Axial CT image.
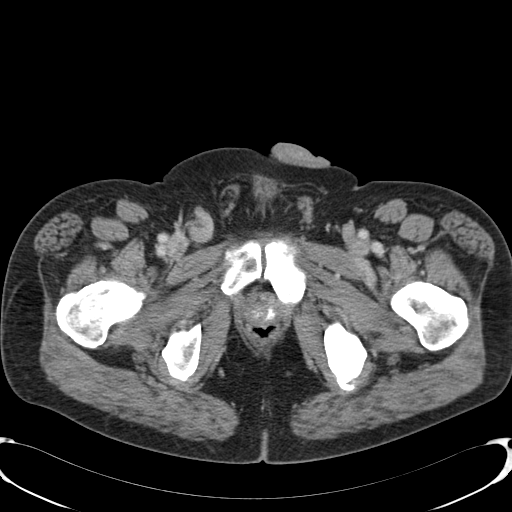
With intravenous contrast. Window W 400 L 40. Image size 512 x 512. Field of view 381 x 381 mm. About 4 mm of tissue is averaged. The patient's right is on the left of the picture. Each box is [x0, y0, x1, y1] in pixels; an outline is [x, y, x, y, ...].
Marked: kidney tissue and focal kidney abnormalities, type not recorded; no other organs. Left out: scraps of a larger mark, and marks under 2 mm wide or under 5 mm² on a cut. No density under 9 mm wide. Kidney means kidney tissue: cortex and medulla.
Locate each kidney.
No kidney is on this slice, which lies roughly 21 cm below the level of the kidneys.
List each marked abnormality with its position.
None.